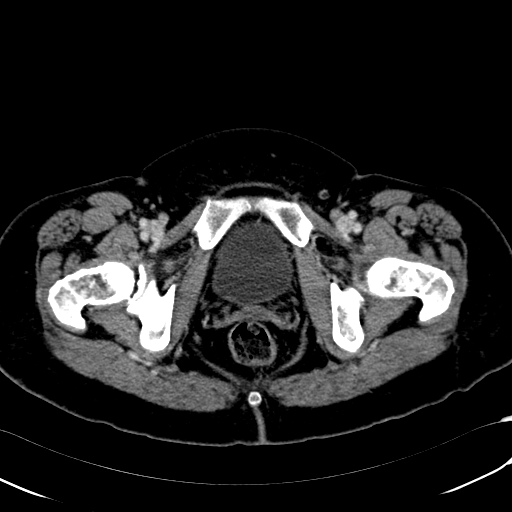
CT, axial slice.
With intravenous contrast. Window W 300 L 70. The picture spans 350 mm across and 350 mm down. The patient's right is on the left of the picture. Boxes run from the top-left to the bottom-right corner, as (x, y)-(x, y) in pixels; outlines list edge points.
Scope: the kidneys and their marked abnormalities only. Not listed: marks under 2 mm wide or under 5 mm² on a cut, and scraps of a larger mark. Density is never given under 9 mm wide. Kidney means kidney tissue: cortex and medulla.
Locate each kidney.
This slice is about 17 cm below the level of the kidneys and shows no kidney.
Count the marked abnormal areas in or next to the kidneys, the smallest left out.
None.